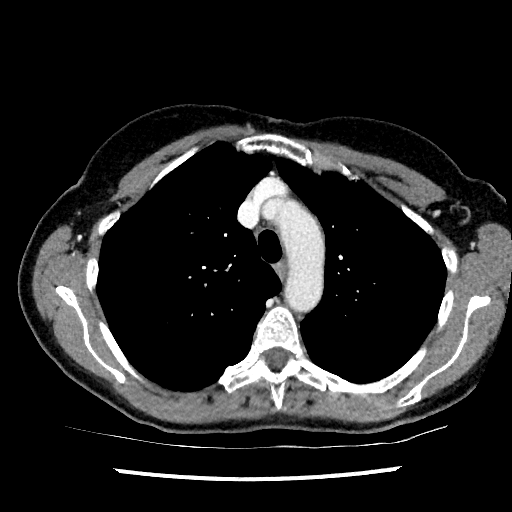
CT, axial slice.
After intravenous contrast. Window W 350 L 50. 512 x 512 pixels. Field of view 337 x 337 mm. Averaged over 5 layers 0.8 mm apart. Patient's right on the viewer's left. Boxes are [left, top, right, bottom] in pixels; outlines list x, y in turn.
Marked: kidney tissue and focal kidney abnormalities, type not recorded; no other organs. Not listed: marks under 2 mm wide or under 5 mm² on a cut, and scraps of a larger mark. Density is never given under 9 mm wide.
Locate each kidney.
This slice is roughly 20 cm above the level of the kidneys and shows no kidney.
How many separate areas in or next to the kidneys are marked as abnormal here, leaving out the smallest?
None.